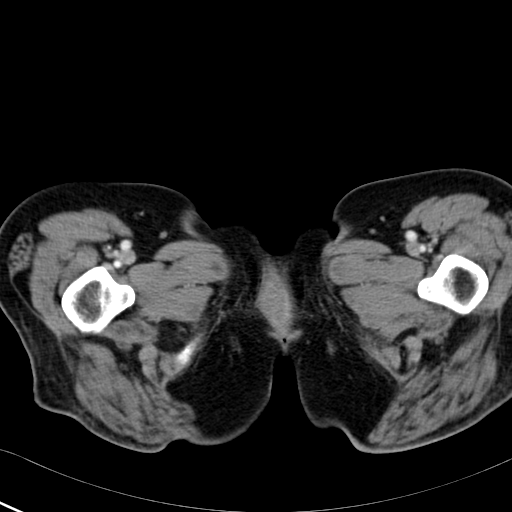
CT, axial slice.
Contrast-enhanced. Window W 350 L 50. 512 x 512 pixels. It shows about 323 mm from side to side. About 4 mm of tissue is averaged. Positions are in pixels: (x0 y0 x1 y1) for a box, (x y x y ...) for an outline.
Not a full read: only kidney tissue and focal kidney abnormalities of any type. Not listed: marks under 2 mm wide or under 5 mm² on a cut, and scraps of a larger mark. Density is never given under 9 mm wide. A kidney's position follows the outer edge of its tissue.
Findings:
No kidney is on this slice, which lies about 22 cm below the level of the kidneys.